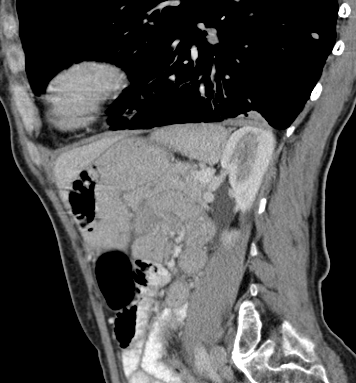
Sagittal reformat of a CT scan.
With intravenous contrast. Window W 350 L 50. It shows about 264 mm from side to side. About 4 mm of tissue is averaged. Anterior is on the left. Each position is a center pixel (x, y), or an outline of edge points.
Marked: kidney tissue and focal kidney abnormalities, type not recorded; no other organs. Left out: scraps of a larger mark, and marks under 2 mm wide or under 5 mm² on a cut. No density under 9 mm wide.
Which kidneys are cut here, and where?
Left kidney tissue: outline (243, 127) (264, 128) (275, 139) (275, 146) (274, 154) (267, 167) (258, 191) (258, 195) (252, 207) (247, 212) (238, 212) (235, 207) (233, 189) (229, 183) (228, 177) (221, 168) (221, 158) (235, 131).
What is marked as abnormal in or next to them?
No focal abnormality is marked in the left kidney on this image.